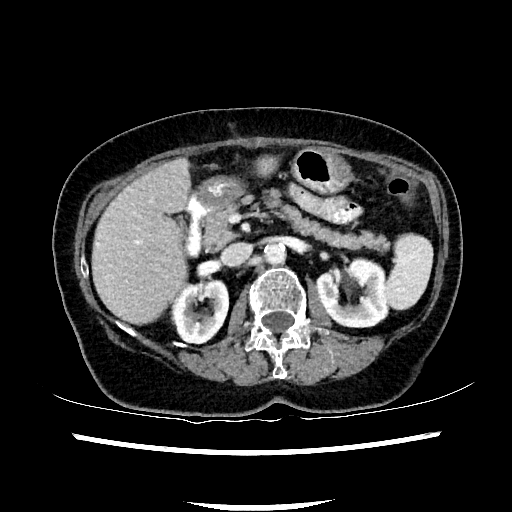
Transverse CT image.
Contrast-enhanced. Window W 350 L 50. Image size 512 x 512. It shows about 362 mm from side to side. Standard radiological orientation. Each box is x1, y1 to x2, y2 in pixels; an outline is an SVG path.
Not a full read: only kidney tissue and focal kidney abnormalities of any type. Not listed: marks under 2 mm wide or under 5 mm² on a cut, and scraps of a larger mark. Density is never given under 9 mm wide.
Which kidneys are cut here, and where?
Right kidney tissue: outline M214 281H222L225 284L228 291L229 309L225 321L222 324L220 330L210 340L203 344L189 343L185 341L183 337L178 333L173 323L171 317L174 304L185 287L196 285L198 287L200 296H198L195 299V302L191 306V312L200 317L203 316L209 312L211 315H213L215 313L213 310L214 304L210 299L205 297L204 288L206 284L212 283Z; the slice crosses its upper pole. Left kidney tissue: outline M356 260L368 261L378 266L383 270L385 277V296L387 299L388 311L384 319L379 320L368 328L348 327L333 320L331 313L327 311V308L321 302L320 295L318 294V278L320 280L323 275L330 274L334 283L337 285L336 303L339 308H351L353 306L354 308L364 299H366L371 292L369 287L364 282L357 279L353 274L352 275L350 271L352 262L353 263Z.
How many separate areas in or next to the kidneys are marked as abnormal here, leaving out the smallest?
None to list on this cut.